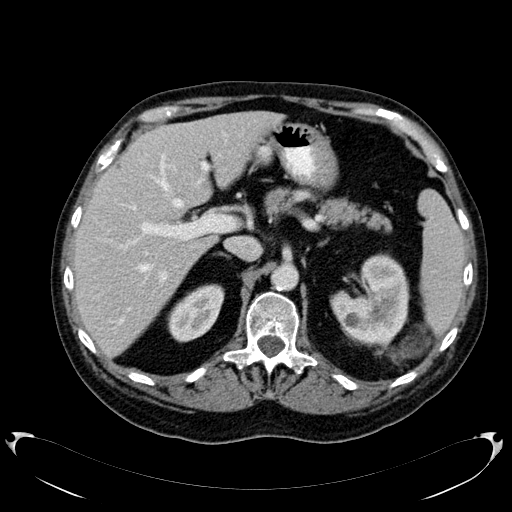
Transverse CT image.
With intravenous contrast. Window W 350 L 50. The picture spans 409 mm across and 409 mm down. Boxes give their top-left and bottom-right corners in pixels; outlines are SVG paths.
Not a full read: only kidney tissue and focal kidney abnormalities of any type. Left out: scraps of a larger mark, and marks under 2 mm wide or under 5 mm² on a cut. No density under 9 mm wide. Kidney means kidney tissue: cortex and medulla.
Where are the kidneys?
Right kidney tissue: outline M208 285H217L218 287L223 289L224 293L222 307L220 308L217 320L207 332L200 335L199 337H196L189 341L179 342L177 339L174 338V336L170 332V314L172 313L178 303L181 302L190 293L194 292L199 288L207 287Z, cut through its upper third. Left kidney tissue: outline M373 256H388L393 258L402 267L408 282L409 301L406 319L401 329L392 339L391 344L393 346L400 344L394 353V360L386 357L377 348V346L362 345L351 341L336 316L332 306L333 297L340 292H345L353 298L367 296L363 288L362 270L364 263Z.
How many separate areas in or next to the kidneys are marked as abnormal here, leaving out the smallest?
Two.
- Focal lesion of the left kidney, posteromedial part, 12 mm, at x1=343 y1=311 x2=359 y2=327; average density 20 HU, close to water in density.
- Focal lesion of the left kidney, posterolateral part, 35 mm, at x1=393 y1=326 x2=429 y2=363; average density -5 HU.
No focal abnormality is marked in the right kidney on this image.